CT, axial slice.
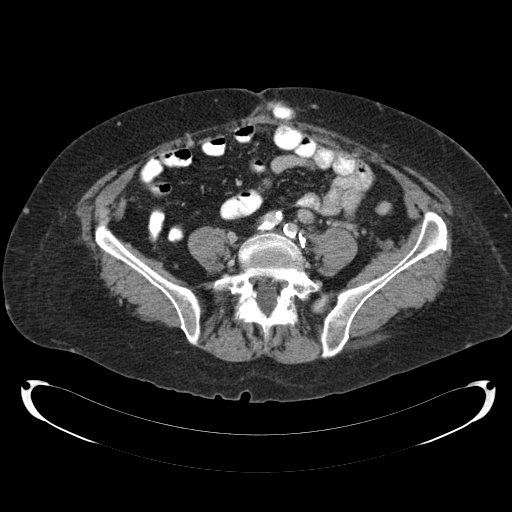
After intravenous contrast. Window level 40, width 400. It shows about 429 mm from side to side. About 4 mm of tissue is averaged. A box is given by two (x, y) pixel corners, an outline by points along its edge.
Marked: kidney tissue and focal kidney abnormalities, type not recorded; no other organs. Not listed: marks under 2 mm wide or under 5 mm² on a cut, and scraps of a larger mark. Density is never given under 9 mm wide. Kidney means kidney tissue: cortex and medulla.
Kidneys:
This slice is roughly 6 cm below the level of the kidney and shows no kidney.